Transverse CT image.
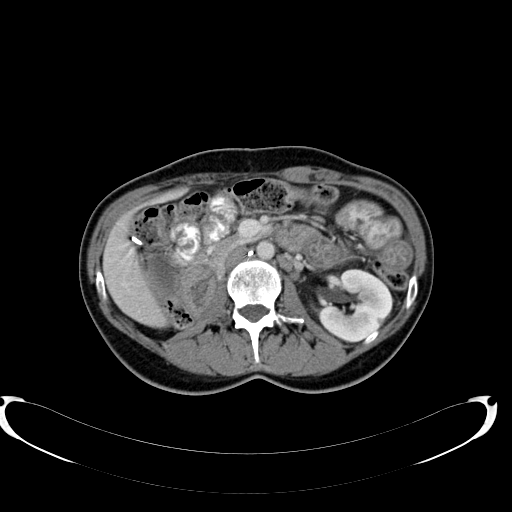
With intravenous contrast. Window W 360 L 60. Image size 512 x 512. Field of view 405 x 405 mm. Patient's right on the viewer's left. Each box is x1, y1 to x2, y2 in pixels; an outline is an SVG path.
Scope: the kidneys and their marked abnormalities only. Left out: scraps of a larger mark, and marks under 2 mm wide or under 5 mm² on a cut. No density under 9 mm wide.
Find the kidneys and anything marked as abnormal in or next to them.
The right renal fossa holds no kidney. Left kidney tissue: outline M349 270H361L376 277L386 285L393 300L392 310L386 318L377 319L376 320L379 327L370 336L360 341H349L341 338L328 330L320 320L321 311L325 307L339 308L342 311L344 310L345 315H347L353 314L356 311V306L362 303V301L358 298V293L352 294L342 285V274L348 271V272Z, at the level of its mid portion.
The left kidney has an abnormality of 7 x 6 mm, posterolateral part, at x1=375 y1=317 x2=385 y2=327.